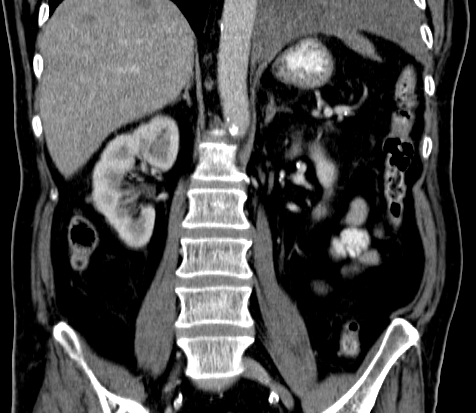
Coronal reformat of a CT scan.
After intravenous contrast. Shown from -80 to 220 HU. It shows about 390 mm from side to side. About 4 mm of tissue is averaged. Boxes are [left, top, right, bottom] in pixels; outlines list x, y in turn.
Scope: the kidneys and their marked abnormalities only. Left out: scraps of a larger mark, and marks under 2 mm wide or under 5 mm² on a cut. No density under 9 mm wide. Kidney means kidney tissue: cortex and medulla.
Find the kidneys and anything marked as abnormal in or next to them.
Right kidney tissue: [90, 115, 181, 252]. Left kidney tissue: in two parts, outline [314, 146, 319, 146, 323, 150, 326, 158, 334, 165, 336, 170, 336, 179, 332, 186, 331, 194, 329, 196, 326, 195, 325, 189, 321, 185, 318, 179, 316, 174, 316, 169, 314, 162, 310, 157, 310, 150] and [312, 205, 327, 220].
No lesion is recorded in either kidney on this cut.